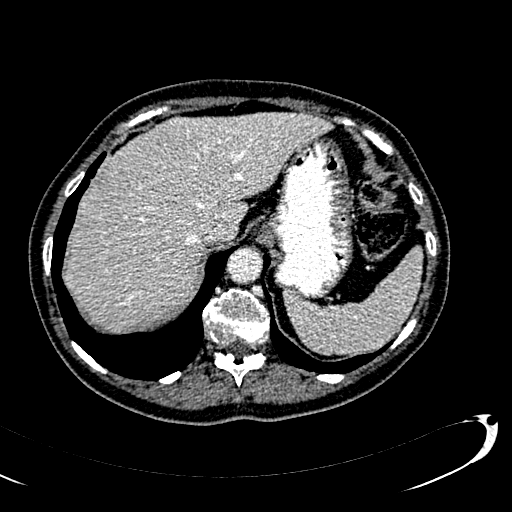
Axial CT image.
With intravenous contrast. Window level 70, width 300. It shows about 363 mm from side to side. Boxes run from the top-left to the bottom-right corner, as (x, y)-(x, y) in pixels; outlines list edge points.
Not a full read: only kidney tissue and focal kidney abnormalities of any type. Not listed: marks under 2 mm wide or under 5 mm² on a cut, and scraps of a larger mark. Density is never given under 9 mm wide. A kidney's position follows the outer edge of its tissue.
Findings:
The slice lies above the level of the kidneys, by less than 3 cm; no kidney tissue is cut.